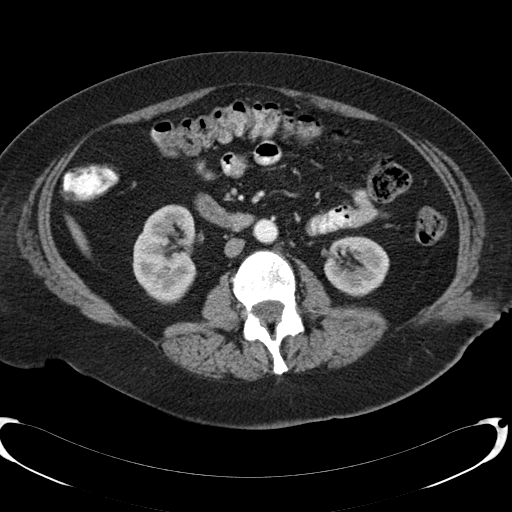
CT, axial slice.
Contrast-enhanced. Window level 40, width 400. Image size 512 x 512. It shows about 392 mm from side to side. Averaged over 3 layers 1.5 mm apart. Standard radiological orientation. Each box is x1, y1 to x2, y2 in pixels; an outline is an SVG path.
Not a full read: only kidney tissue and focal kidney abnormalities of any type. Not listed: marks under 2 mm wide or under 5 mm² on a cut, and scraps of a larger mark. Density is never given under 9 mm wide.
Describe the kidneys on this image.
Right kidney x1=130 y1=204 x2=198 y2=305. Left kidney tissue: x1=324 y1=235 x2=390 y2=297.
No focal abnormality is marked in either kidney on this image.